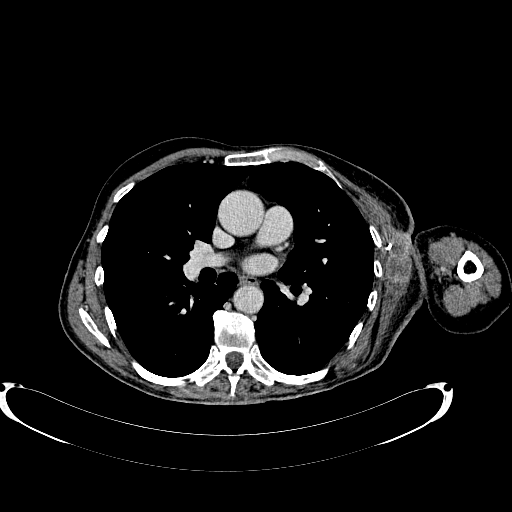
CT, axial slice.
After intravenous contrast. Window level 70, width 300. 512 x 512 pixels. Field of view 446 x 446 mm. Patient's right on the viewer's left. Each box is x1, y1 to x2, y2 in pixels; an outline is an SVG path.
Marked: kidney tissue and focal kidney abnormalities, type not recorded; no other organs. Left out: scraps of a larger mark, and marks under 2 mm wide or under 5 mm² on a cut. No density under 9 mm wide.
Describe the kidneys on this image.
No kidney is on this slice, which lies roughly 15 cm above the level of the kidneys.